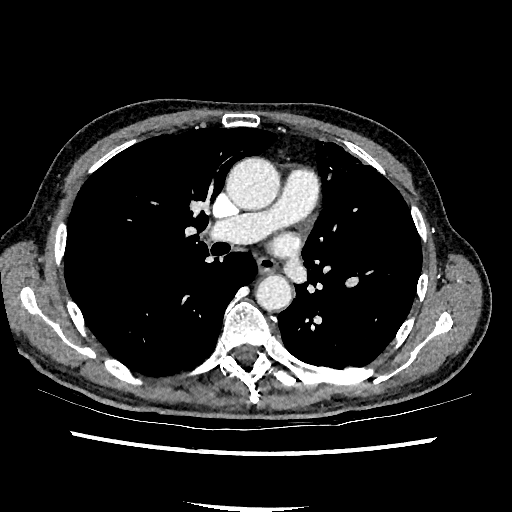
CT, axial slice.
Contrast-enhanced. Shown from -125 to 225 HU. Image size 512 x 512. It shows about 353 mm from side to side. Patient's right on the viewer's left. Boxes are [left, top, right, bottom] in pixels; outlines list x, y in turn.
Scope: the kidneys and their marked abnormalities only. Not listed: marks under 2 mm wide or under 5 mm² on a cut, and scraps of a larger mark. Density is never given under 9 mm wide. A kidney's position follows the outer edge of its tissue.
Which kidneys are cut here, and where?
This slice is about 13 cm above the level of the kidneys and shows no kidney.
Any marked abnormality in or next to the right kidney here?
No.
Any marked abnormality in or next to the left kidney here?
No.